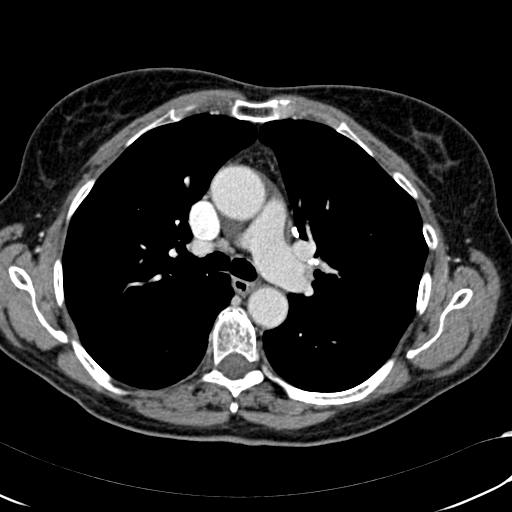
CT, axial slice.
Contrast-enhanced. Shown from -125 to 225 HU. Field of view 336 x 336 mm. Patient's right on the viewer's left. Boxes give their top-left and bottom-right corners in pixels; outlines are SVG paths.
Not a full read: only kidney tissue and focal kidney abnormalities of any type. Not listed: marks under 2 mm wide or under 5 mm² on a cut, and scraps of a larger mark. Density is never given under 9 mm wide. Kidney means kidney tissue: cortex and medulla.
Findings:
No kidney is on this slice, which lies about 16 cm above the level of the kidneys.